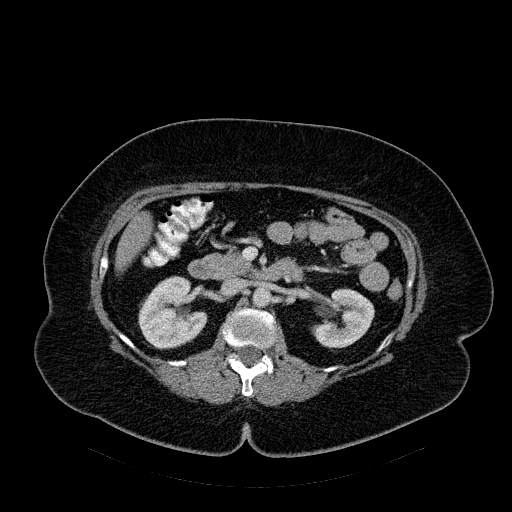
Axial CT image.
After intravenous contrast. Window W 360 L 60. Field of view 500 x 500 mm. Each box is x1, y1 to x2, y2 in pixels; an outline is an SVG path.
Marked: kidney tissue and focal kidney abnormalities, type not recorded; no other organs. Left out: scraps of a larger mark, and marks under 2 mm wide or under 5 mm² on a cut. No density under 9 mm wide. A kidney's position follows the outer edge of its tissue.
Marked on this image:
Right kidney x1=137 y1=276 x2=209 y2=349, cut through its middle third. Left kidney tissue: x1=311 y1=287 x2=376 y2=349, cut through its middle third.
No abnormality is recorded in either kidney on this cut.